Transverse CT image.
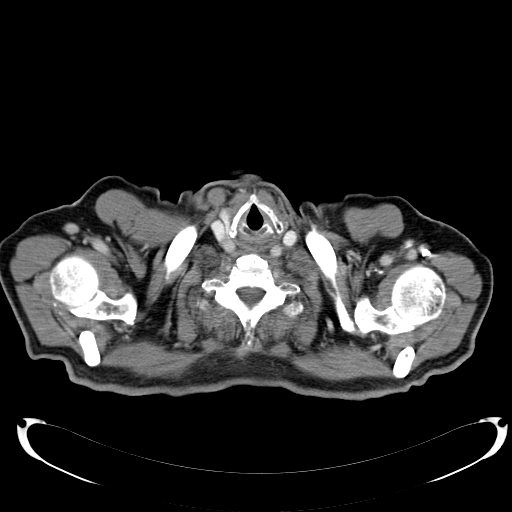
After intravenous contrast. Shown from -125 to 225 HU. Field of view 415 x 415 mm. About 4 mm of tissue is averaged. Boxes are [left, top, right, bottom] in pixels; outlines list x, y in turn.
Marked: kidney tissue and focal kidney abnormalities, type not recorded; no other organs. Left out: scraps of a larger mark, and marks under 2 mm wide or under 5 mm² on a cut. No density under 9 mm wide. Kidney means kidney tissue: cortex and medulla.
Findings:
This slice is roughly 32 cm above the level of the kidneys and shows no kidney.